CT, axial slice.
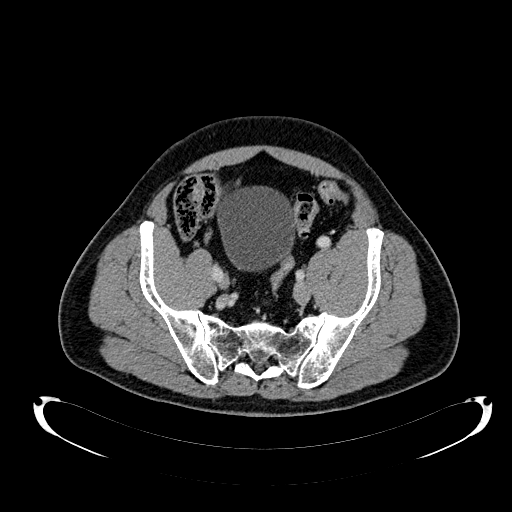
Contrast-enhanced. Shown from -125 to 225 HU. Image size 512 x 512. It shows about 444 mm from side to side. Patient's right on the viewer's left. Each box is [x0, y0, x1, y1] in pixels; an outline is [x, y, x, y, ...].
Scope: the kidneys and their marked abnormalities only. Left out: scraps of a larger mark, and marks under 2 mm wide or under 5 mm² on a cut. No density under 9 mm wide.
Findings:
The slice lies below the level of the kidneys, by about 9 cm; no kidney tissue is cut.